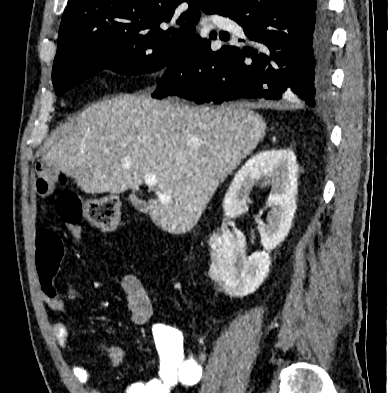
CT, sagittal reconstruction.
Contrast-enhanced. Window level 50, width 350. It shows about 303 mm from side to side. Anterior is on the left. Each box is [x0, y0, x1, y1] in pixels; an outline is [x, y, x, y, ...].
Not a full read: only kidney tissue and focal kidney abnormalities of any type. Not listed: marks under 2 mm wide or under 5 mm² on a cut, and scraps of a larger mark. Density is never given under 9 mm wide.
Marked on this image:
Right kidney [209, 145, 300, 298].
The right kidney has an abnormality of 5 x 5 mm, anterior interpolar region, at [215, 228, 223, 237]. Abnormality of the right kidney, at [232, 262, 243, 270]; seen only at its margin on this cut.
Impression: two marked abnormalities on this image.